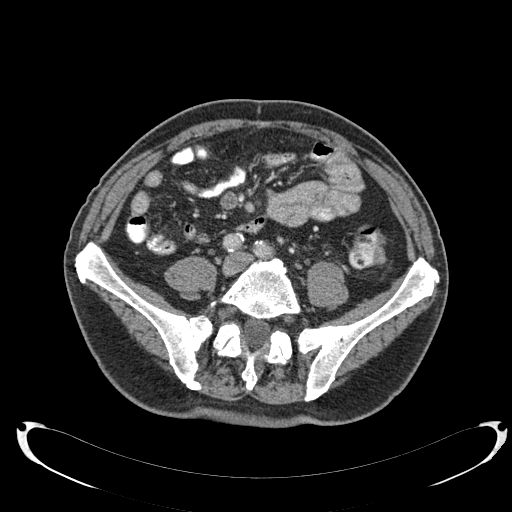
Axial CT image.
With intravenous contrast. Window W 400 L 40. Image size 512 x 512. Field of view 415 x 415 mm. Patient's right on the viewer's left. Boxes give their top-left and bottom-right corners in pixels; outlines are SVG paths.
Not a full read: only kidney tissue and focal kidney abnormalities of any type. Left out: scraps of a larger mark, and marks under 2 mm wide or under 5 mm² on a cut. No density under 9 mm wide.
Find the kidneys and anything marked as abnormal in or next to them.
The slice lies below the level of the kidneys, by roughly 4 cm; no kidney tissue is cut.